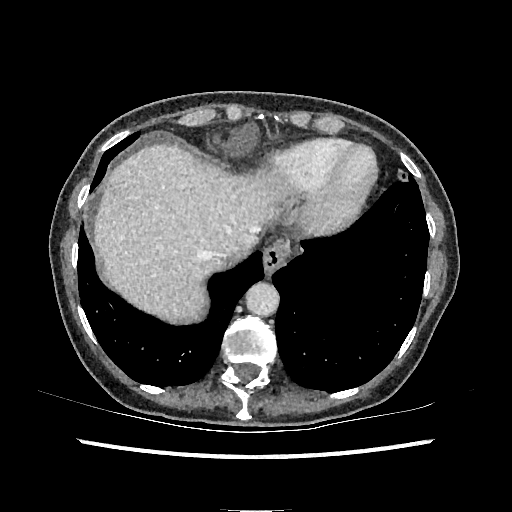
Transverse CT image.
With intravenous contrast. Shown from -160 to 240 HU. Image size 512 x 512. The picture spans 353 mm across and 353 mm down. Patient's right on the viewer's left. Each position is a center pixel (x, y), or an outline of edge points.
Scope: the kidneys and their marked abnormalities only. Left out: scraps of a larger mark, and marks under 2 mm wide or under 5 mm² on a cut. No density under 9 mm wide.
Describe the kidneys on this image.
The slice lies above the level of the kidneys, by about 4 cm; no kidney tissue is cut.